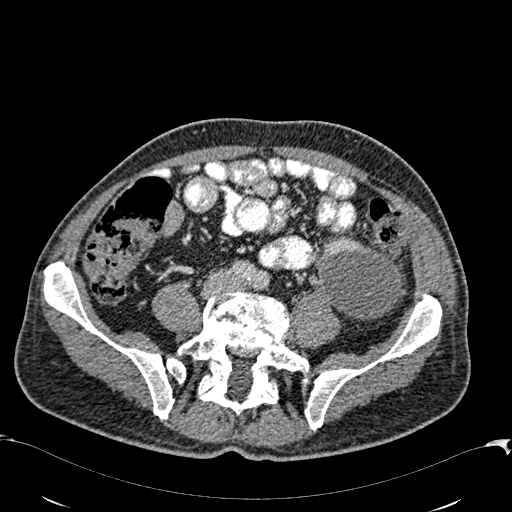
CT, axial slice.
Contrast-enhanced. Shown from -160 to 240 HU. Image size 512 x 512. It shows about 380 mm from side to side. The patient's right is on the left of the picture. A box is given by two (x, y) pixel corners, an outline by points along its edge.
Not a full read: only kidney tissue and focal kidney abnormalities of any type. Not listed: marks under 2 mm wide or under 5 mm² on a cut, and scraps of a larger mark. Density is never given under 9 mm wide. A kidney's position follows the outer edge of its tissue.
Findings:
No right kidney on this image. Left kidney tissue: outline (340, 238) (352, 238) (366, 245) (360, 249) (354, 249) (324, 255) (324, 252) (328, 245) (333, 240).
Abnormality of the left kidney, 66 x 53 mm, outline (363, 247) (369, 247) (387, 257) (397, 268) (400, 276) (400, 295) (395, 308) (387, 315) (376, 319) (354, 317) (340, 312) (330, 303) (322, 285) (320, 265) (323, 255) (359, 249); mean about 25 HU, darker than the nearby kidney tissue (about 110 HU).